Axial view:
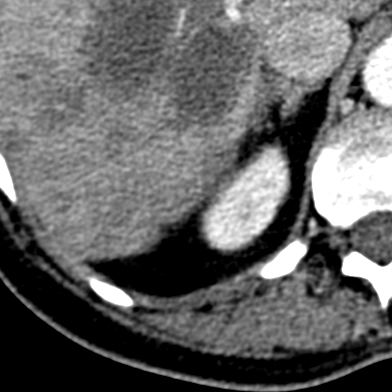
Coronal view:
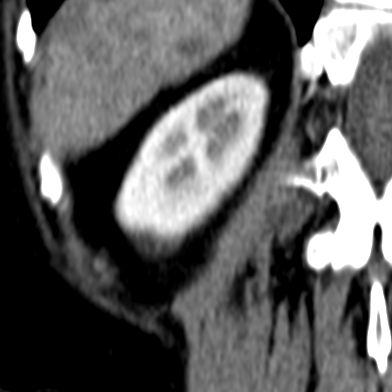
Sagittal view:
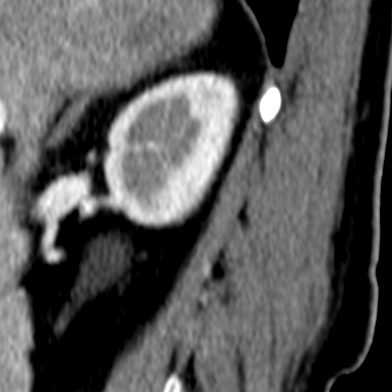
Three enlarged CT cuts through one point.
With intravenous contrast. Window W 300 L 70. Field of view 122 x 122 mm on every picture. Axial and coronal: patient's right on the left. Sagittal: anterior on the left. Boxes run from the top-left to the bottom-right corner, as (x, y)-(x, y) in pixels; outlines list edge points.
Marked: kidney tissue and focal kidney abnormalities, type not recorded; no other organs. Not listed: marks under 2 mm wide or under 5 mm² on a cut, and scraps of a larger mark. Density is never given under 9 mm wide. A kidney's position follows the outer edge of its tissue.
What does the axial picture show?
The right renal parenchyma is at (200, 144)-(294, 254); the slice crosses its upper pole.
No focal abnormality is marked in the right kidney on this image.
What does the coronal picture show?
The right renal parenchyma is at (113, 71)-(272, 243).
No abnormality is recorded in the right kidney on this cut.
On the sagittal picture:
Right kidney tissue: (102, 70)-(241, 228).
No focal abnormality is marked in the right kidney on this image.